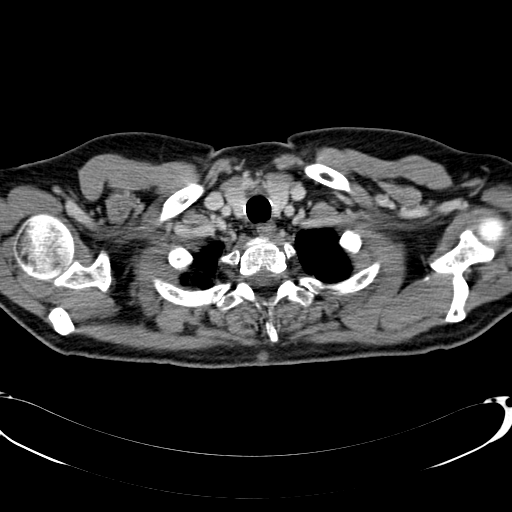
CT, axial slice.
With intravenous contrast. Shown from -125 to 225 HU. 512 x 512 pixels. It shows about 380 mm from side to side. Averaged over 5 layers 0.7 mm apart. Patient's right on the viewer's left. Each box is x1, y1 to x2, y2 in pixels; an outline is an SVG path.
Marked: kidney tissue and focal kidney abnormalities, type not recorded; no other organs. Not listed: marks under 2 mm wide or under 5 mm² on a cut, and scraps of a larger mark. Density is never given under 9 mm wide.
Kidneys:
The slice lies above the level of the kidneys, by about 24 cm; no kidney tissue is cut.